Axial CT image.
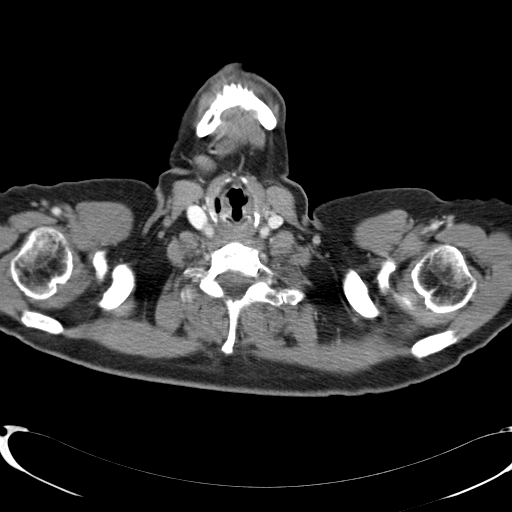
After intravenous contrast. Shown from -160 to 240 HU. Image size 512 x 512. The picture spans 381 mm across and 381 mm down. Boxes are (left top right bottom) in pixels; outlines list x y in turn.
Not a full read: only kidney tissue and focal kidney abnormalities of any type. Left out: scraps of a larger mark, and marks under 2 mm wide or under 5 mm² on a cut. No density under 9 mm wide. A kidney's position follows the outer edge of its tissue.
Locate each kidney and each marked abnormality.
No kidney is on this slice, which lies about 27 cm above the level of the kidneys.